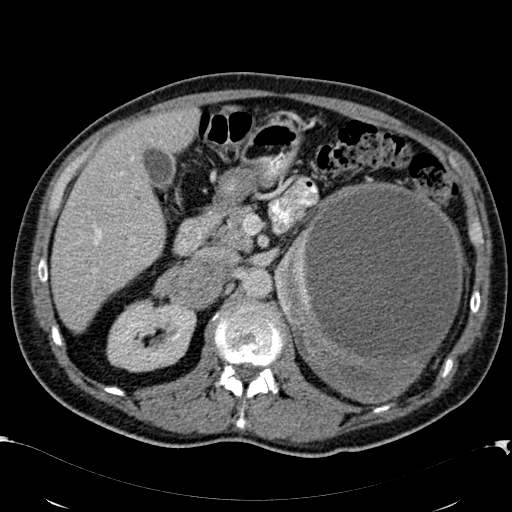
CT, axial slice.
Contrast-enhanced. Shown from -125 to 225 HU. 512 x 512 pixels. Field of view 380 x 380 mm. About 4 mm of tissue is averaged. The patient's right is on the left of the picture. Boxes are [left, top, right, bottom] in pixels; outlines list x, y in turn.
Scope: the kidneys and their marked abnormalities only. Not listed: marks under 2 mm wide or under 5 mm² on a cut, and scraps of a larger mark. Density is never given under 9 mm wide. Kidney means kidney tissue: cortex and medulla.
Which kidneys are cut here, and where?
The right renal parenchyma is at [107, 302, 199, 374]. Left kidney tissue: outline [323, 202, 323, 207, 318, 214, 311, 231, 307, 237, 305, 248, 307, 289, 314, 318, 320, 328, 333, 342, 341, 348, 354, 354, 370, 357, 397, 358, 414, 356, 419, 355, 436, 347, 429, 363, 415, 380, 414, 383, 403, 393, 393, 397, 393, 399, 386, 400, 381, 403, 362, 403, 356, 399, 345, 396, 343, 393, 345, 392, 343, 391, 318, 376, 305, 365, 291, 335, 289, 324, 286, 320, 286, 316, 284, 316, 282, 306, 278, 299, 277, 287, 275, 283, 276, 270, 278, 269, 279, 264, 281, 266, 281, 265, 293, 245, 303, 224, 311, 212].
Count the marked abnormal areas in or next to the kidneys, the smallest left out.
One.
- The left kidney has a lesion of 136 by 124 mm, outline [361, 184, 393, 184, 417, 192, 432, 202, 442, 212, 451, 224, 452, 228, 454, 229, 455, 237, 457, 237, 457, 242, 459, 243, 462, 255, 462, 284, 459, 301, 455, 309, 455, 316, 452, 318, 448, 329, 438, 345, 420, 355, 398, 358, 377, 358, 353, 354, 340, 348, 332, 342, 320, 329, 314, 319, 306, 283, 305, 247, 307, 236, 326, 199, 346, 187]; mean about 10 HU, near water density.
The right kidney shows no marked lesion here.